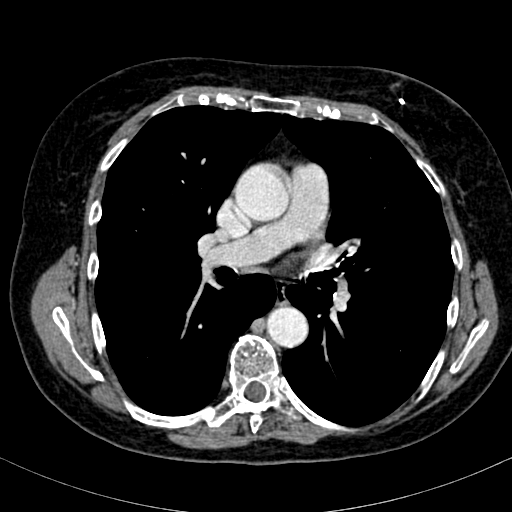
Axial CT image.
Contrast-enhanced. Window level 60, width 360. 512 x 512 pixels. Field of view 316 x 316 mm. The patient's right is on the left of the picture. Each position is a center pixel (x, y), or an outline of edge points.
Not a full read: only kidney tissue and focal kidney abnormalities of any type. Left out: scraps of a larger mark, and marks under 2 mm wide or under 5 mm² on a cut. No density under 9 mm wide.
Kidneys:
No kidney is on this slice, which lies about 8 cm above the level of the kidneys.